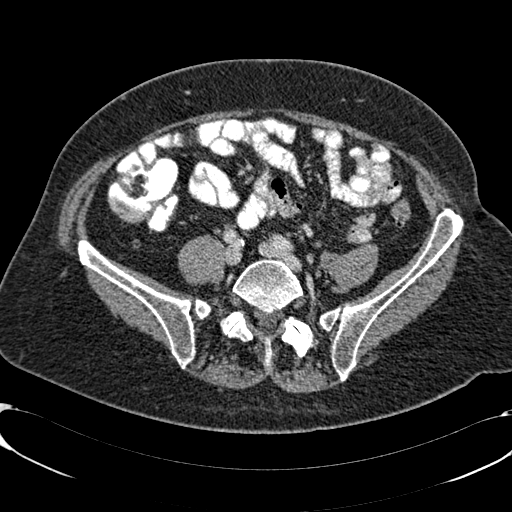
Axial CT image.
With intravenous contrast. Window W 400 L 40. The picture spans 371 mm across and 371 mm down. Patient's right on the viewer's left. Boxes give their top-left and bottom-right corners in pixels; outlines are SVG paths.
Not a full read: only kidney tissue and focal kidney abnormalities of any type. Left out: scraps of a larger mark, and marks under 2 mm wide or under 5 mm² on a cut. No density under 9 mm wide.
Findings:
The slice lies below the level of the kidneys, by about 4 cm; no kidney tissue is cut.